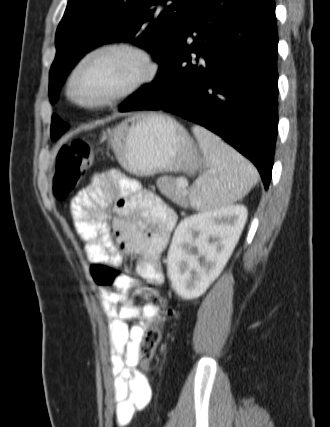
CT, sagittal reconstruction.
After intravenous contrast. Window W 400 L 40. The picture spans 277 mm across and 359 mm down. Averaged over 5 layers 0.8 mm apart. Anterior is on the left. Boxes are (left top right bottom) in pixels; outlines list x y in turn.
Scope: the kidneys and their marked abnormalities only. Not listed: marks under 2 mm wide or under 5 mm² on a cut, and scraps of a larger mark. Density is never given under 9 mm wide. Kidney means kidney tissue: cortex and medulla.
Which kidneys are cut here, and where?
The left renal parenchyma is at (165 202 250 302).
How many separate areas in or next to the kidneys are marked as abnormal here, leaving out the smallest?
None.
No focal abnormality is marked in the left kidney on this image.